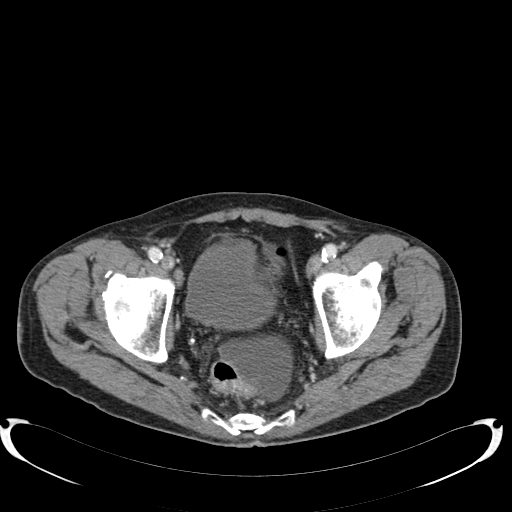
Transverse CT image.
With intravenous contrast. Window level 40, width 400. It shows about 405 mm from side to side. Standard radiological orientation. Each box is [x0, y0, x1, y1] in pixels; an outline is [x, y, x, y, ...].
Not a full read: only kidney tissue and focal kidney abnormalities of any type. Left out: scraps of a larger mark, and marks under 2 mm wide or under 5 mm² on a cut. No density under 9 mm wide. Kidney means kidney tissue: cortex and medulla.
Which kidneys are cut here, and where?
No kidney is on this slice, which lies roughly 13 cm below the level of the kidney.
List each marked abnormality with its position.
None.